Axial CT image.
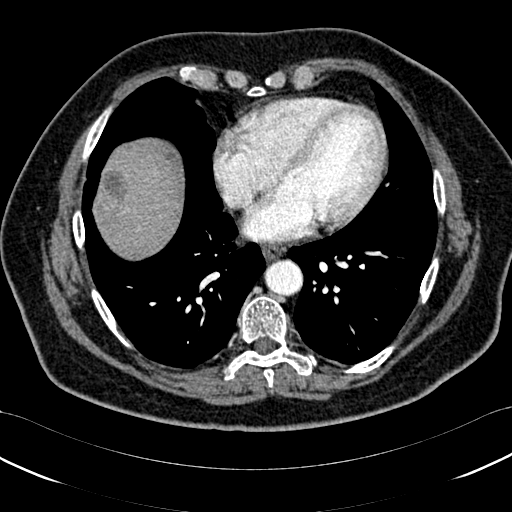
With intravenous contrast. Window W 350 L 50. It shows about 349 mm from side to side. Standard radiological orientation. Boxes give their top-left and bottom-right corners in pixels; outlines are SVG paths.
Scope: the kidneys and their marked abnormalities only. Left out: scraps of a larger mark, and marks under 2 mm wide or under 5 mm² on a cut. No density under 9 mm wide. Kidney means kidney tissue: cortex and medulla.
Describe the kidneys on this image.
The slice lies above the level of the kidneys, by about 7 cm; no kidney tissue is cut.